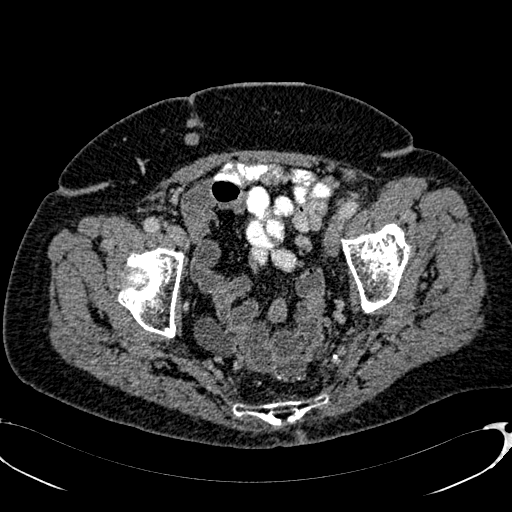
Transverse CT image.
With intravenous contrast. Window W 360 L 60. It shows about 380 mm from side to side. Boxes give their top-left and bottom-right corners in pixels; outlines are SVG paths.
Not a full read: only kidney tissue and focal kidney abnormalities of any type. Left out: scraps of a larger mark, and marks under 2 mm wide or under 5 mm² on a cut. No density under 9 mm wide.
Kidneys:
No kidney is on this slice, which lies roughly 10 cm below the level of the kidneys.